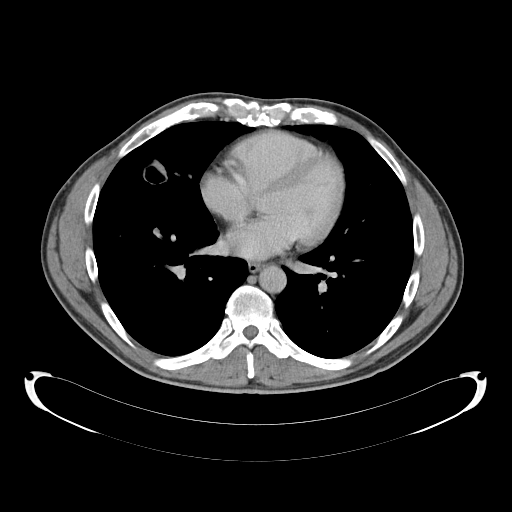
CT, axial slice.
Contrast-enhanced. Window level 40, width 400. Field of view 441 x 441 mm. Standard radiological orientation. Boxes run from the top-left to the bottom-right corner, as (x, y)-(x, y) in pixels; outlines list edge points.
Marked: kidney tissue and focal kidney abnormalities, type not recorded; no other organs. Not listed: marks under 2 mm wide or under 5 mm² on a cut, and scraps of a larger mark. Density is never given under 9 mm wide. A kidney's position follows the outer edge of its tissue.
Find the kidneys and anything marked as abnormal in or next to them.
This slice is about 12 cm above the level of the kidneys and shows no kidney.